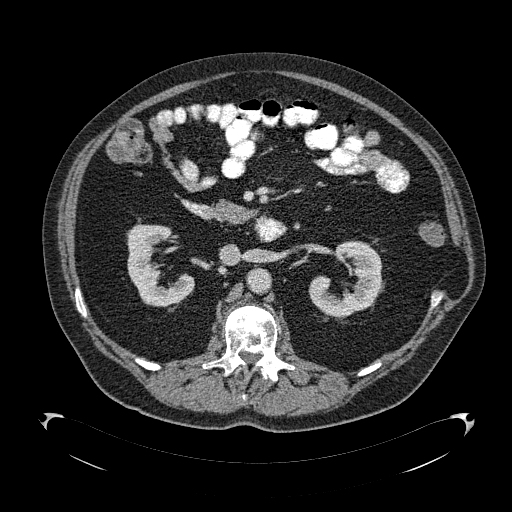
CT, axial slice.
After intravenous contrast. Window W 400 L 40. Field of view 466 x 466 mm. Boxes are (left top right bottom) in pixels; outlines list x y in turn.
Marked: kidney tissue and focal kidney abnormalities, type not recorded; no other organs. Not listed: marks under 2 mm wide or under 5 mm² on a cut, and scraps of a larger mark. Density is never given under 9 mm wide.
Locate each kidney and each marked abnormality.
Right kidney tissue: (125 223 197 309). The left renal parenchyma is at (307 238 384 318).
Abnormality of the right kidney, at (166 306 178 313); only its edge is cut here.
No focal abnormality is marked in the left kidney on this image.